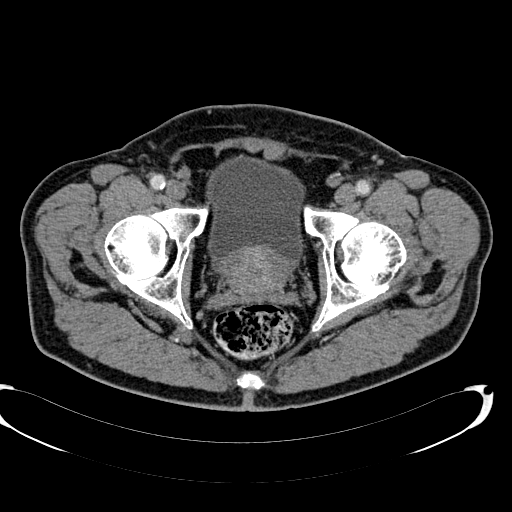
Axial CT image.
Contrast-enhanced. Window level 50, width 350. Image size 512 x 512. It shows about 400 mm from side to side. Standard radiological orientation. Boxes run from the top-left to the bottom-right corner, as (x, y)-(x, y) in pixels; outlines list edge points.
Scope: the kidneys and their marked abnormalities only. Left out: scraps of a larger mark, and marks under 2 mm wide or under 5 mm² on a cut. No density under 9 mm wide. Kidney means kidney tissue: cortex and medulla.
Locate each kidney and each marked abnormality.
The slice lies below the level of the kidney, by about 16 cm; no kidney tissue is cut.